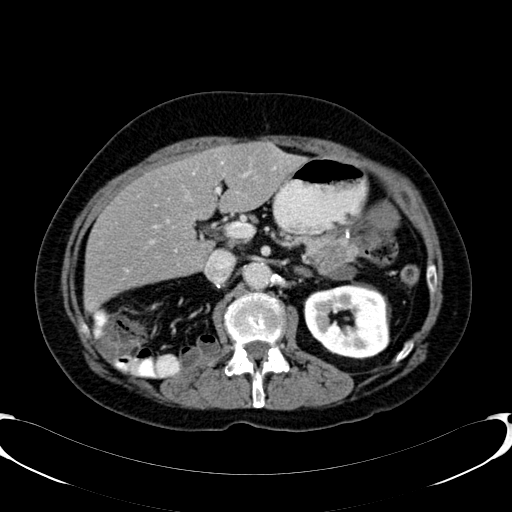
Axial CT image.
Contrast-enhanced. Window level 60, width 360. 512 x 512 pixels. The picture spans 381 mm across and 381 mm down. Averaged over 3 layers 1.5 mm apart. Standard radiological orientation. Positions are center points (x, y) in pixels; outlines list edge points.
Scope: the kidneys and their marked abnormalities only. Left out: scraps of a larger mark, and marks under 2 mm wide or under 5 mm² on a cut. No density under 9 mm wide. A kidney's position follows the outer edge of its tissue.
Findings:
The right kidney is absent. Left kidney tissue: outline (341, 286) (357, 286) (358, 288) (375, 290) (384, 298) (384, 301) (386, 302) (386, 316) (388, 324) (388, 335) (390, 336) (390, 341) (388, 342) (387, 347) (382, 352) (377, 353) (374, 356) (364, 357) (361, 359) (355, 357) (339, 355) (338, 353) (329, 351) (310, 332) (306, 324) (305, 318) (306, 300) (313, 293) (326, 292) (327, 290) (340, 288).
No focal abnormality is marked in the left kidney on this image.